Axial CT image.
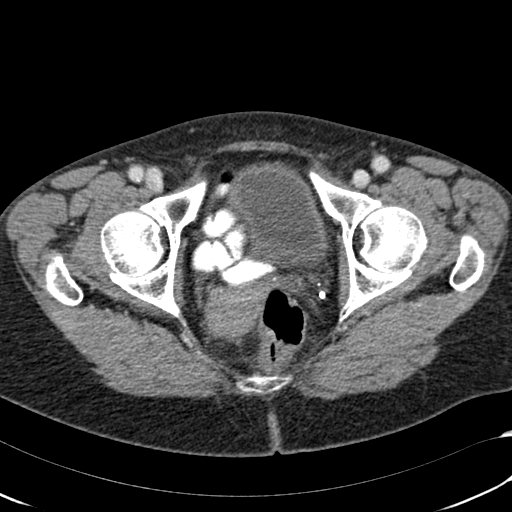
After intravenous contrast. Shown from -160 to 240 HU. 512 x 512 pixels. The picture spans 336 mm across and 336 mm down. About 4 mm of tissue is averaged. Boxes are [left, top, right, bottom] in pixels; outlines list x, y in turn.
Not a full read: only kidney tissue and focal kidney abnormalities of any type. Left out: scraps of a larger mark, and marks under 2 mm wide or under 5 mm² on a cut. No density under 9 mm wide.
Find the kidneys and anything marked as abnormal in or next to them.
The slice lies below the level of the kidneys, by roughly 15 cm; no kidney tissue is cut.